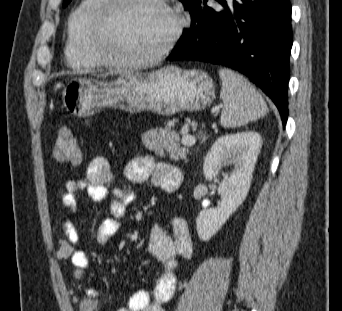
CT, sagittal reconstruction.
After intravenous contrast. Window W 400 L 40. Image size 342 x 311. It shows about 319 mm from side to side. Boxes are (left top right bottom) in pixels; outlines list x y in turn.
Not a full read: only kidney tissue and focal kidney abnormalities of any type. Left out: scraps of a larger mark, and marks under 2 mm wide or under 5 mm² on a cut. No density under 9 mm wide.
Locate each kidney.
Left kidney tissue: outline (237 132 257 132 261 138 261 145 253 170 250 189 246 194 241 205 226 220 223 226 218 229 211 237 204 238 197 229 200 211 208 211 212 208 216 208 219 205 226 189 225 174 230 169 227 166 225 166 221 170 223 176 217 180 210 180 204 174 204 162 212 149 214 142 227 135 231 135).
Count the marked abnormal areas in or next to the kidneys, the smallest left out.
None.
No abnormality is recorded in the left kidney on this cut.